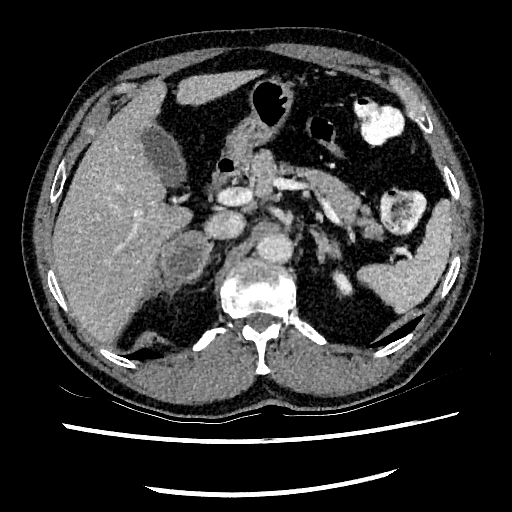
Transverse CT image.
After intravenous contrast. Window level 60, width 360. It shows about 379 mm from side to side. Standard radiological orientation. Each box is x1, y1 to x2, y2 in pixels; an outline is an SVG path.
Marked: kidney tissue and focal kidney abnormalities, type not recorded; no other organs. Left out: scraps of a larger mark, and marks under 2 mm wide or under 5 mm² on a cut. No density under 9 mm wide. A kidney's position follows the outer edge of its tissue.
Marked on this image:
No right kidney tissue is outlined on this cut, only the mass. The left renal parenchyma is at x1=329 y1=268 x2=356 y2=298, at the level of its upper third.
Mass next to the right kidney, 49 mm, outline M188 231L200 232L209 240L210 251L207 263L196 279L177 287L173 291H167L163 283L161 274L159 252L165 243Z; probably arising from the adrenal gland; mean about 50 HU.
No lesion is recorded in the left kidney on this cut.